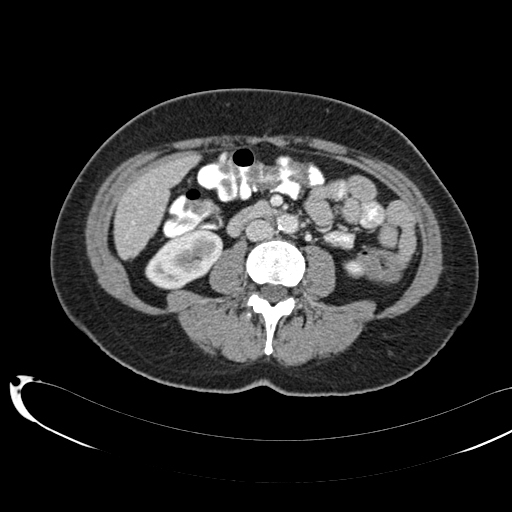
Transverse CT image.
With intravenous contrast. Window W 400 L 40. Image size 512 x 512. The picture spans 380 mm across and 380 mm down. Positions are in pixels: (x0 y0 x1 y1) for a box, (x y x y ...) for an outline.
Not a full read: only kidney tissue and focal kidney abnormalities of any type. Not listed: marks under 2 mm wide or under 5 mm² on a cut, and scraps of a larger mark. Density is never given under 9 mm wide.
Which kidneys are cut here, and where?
Right kidney (144 229 223 289), cut through its lower pole. The left renal parenchyma is at (345 260 363 277).
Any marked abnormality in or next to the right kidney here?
No. No abnormality is recorded in the right kidney on this cut.
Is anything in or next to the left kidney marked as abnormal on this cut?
No. No focal abnormality is marked in the left kidney on this image.